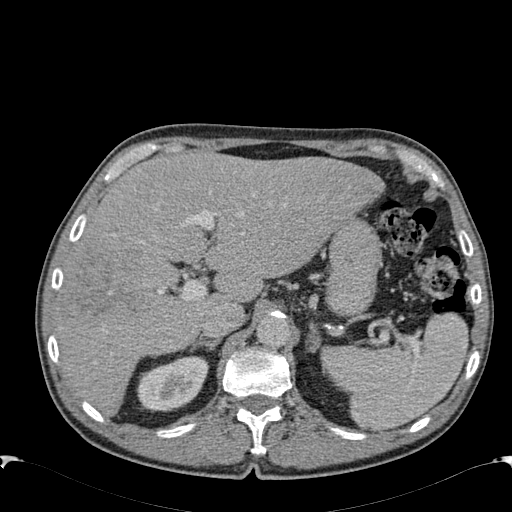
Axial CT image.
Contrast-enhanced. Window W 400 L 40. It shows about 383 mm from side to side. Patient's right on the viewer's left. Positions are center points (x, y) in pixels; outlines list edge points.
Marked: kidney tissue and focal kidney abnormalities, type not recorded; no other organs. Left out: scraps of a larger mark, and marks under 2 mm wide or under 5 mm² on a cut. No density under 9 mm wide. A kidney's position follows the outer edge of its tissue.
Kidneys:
Right kidney tissue: outline (183, 358) (198, 358) (206, 363) (207, 370) (205, 379) (198, 394) (190, 402) (179, 408) (165, 411) (155, 411) (149, 409) (139, 399) (139, 384) (143, 375) (157, 366) (169, 364), at the level of its upper pole. This cut lies at the very end of the left kidney.
No focal abnormality is recorded in the right kidney on this cut.